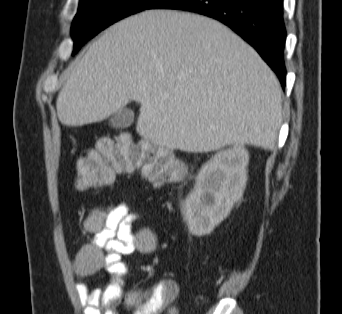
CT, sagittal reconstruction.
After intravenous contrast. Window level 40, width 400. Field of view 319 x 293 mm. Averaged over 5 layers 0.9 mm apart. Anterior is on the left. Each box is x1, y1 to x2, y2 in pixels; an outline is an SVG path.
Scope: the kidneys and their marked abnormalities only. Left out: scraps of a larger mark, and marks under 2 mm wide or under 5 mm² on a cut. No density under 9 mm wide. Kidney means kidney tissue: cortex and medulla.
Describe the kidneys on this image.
Right kidney tissue: x1=180 y1=144 x2=251 y2=238.
No lesion is recorded in the right kidney on this cut.